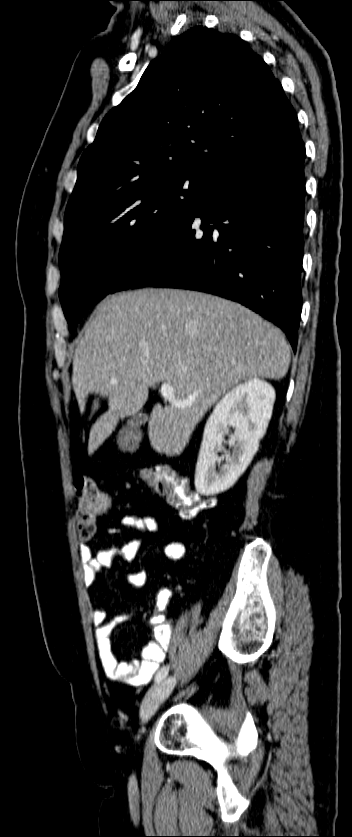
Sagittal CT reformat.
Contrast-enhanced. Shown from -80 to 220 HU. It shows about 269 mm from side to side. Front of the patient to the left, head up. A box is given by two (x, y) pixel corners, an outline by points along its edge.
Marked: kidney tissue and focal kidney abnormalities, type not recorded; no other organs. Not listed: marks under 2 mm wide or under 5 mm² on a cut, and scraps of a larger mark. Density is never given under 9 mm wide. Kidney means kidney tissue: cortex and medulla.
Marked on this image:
Right kidney (193, 378)-(277, 500).
No focal abnormality is marked in the right kidney on this image.